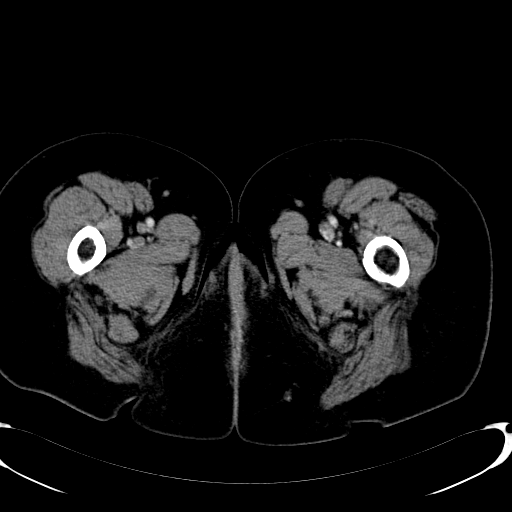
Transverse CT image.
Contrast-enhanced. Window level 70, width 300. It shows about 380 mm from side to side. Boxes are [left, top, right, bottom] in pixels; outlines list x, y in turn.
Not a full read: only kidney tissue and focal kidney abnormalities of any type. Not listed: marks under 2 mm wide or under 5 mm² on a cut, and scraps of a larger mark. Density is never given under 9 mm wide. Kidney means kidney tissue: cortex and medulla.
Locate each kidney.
No kidney is on this slice, which lies roughly 24 cm below the level of the kidneys.
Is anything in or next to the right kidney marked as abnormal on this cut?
No.
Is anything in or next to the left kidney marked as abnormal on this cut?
No.